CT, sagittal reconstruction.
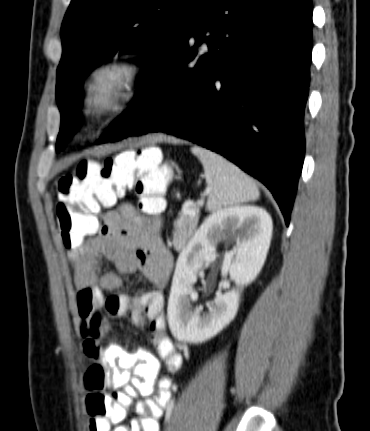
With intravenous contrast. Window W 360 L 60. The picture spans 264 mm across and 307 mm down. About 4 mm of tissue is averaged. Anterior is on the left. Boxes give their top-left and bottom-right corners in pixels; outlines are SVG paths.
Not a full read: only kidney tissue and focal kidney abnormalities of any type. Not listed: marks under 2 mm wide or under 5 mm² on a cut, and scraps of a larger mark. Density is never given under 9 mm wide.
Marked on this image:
Left kidney x1=165 y1=203 x2=275 y2=346.
The left kidney shows no marked lesion here.